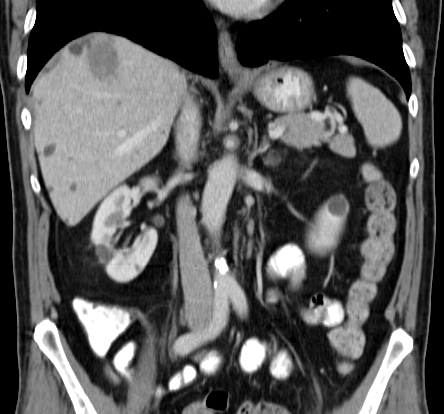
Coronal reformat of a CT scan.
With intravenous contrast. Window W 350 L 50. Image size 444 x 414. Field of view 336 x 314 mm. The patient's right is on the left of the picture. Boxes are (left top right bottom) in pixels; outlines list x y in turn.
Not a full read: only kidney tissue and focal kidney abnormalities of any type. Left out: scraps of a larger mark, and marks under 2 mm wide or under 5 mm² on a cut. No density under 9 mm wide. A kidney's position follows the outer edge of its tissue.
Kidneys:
Right kidney tissue: in two parts, outline (125 184 134 189 131 199 131 211 127 219 119 225 119 228 113 239 114 247 118 251 123 251 127 248 131 248 138 237 147 229 150 228 154 228 156 230 157 241 156 247 147 265 139 273 139 275 129 283 116 283 113 279 111 279 105 270 105 266 113 256 112 253 105 245 101 244 94 246 91 241 91 234 93 230 95 215 103 200 115 188) and (139 175 159 192). Left kidney tissue: outline (327 204 331 213 334 216 338 218 342 218 344 216 347 217 342 224 342 230 339 234 335 246 326 251 323 255 318 255 310 248 308 237 312 227 315 224 317 214 320 209).
- 17 x 12 mm focal lesion of the right kidney, lateral lower pole, at (94 243 114 266); average density 25 HU, darker than the nearby kidney tissue (about 135 HU).
- Right renal focal lesion, at (134 264 141 272); under 5 mm on this cut.
- The left kidney has a focal lesion of 18 x 14 mm, at (327 195 348 219); attenuation near 15 HU, hypodense to the adjacent parenchyma (130 HU).